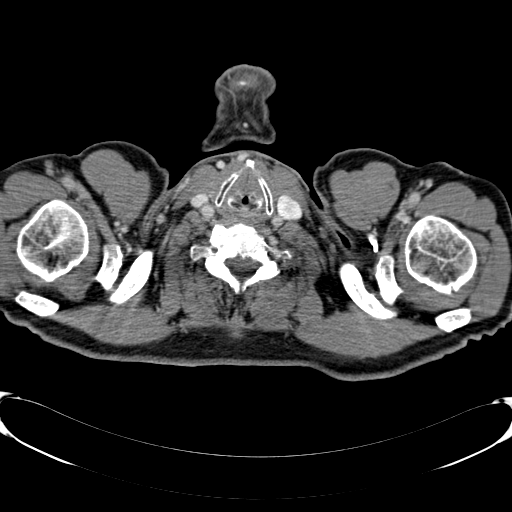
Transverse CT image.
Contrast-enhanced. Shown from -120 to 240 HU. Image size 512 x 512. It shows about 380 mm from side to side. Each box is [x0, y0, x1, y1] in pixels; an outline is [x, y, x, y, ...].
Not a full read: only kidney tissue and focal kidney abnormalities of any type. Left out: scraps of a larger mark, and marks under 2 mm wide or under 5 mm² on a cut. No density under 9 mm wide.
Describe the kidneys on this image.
This slice is roughly 30 cm above the level of the kidneys and shows no kidney.